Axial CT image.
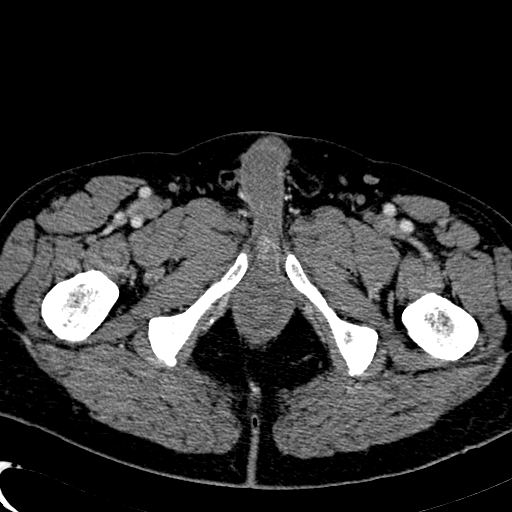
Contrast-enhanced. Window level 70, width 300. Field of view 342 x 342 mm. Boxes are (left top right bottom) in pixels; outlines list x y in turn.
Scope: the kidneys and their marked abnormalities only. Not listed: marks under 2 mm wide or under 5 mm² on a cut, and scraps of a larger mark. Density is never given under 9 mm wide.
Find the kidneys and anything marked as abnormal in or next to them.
The slice lies below the level of the kidneys, by about 20 cm; no kidney tissue is cut.